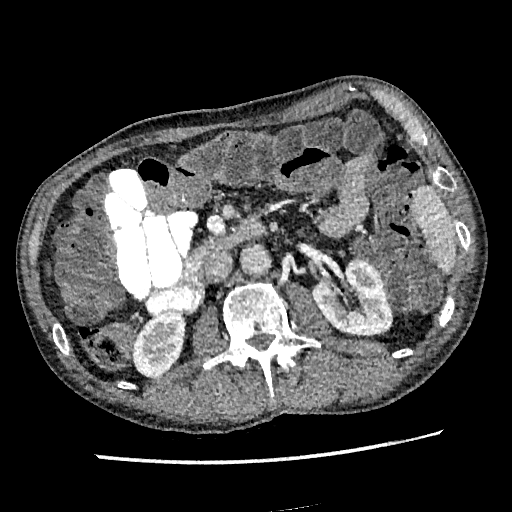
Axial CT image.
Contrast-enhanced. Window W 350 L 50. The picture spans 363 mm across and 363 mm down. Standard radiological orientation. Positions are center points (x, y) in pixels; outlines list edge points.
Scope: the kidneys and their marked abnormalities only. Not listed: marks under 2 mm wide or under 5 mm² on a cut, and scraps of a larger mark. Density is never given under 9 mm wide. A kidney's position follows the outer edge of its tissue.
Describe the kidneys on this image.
Right kidney tissue: outline (163, 313) (176, 313) (183, 317) (183, 320) (185, 322) (185, 334) (183, 336) (182, 353) (177, 361) (164, 374) (159, 377) (147, 377) (143, 375) (135, 365) (133, 356) (135, 344) (144, 327) (155, 317) (160, 316), cut through its lower third. Left kidney tissue: outline (354, 260) (361, 260) (365, 262) (378, 274) (391, 309) (392, 325) (389, 326) (383, 332) (376, 335) (354, 335) (342, 331) (334, 326) (325, 317) (318, 306) (315, 295) (313, 298) (313, 290) (321, 282) (325, 280) (331, 280) (339, 286) (339, 297) (339, 298) (341, 295) (342, 301) (344, 302) (347, 308) (356, 312) (363, 310) (365, 308) (364, 307) (366, 302) (350, 289) (347, 279) (348, 278) (346, 276) (346, 267).
No abnormality is recorded in either kidney on this cut.